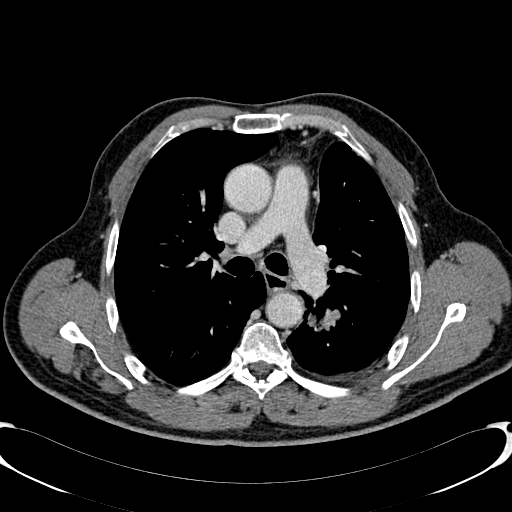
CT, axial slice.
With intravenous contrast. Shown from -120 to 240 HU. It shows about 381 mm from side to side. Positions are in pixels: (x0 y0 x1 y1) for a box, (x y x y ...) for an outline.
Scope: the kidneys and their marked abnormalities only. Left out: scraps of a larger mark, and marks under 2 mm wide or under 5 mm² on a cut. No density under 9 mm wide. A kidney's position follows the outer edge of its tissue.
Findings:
The slice lies above the level of the kidneys, by roughly 18 cm; no kidney tissue is cut.